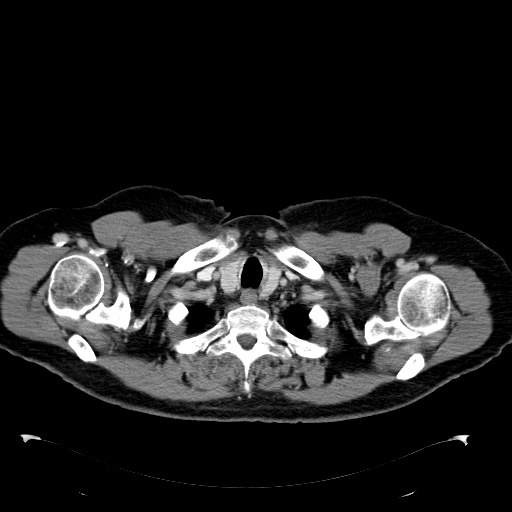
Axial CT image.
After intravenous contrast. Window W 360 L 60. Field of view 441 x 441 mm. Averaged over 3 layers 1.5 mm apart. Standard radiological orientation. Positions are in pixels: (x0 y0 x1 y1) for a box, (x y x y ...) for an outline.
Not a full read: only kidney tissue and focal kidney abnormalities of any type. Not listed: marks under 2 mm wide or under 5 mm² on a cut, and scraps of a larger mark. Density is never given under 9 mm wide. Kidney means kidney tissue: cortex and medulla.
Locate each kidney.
This slice is about 24 cm above the level of the kidneys and shows no kidney.
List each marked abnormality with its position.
None.